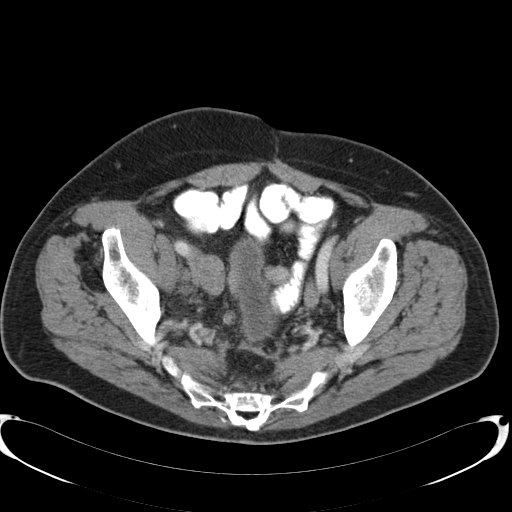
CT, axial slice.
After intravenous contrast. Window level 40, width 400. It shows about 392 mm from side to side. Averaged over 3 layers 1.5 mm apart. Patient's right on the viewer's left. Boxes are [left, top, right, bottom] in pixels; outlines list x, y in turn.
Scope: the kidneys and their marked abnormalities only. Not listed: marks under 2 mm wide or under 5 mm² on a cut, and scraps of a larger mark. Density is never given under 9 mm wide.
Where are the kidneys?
This slice is about 10 cm below the level of the kidneys and shows no kidney.
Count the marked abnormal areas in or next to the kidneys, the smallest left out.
None.